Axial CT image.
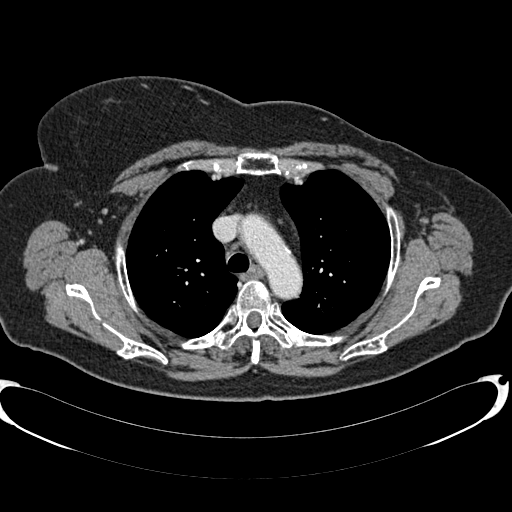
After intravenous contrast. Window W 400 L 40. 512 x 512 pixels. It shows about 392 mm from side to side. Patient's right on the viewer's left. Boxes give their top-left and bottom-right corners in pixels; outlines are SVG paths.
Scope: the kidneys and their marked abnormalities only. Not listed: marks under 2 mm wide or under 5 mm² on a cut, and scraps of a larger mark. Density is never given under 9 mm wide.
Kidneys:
This slice is roughly 17 cm above the level of the kidneys and shows no kidney.